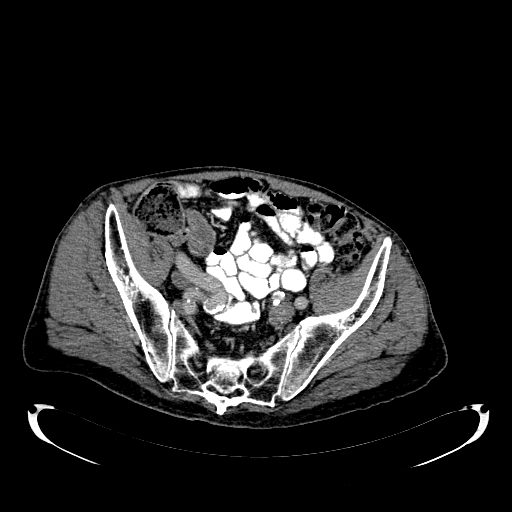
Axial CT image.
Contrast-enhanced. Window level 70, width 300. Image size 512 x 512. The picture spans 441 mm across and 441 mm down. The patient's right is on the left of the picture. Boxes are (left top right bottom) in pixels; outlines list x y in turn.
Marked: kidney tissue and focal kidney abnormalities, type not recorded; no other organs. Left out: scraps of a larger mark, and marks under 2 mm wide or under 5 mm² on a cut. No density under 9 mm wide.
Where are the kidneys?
The slice lies below the level of the kidneys, by roughly 6 cm; no kidney tissue is cut.
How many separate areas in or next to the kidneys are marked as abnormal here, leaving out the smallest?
None.